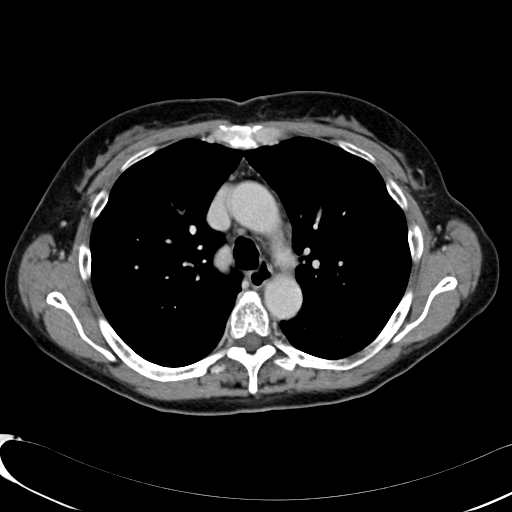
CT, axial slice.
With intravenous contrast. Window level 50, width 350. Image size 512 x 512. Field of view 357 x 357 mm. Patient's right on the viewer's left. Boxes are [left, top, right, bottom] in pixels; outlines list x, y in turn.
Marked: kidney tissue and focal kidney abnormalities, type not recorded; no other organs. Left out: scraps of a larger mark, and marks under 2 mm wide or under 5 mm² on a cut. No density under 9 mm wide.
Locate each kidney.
This slice is about 18 cm above the level of the kidneys and shows no kidney.
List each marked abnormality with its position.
None.